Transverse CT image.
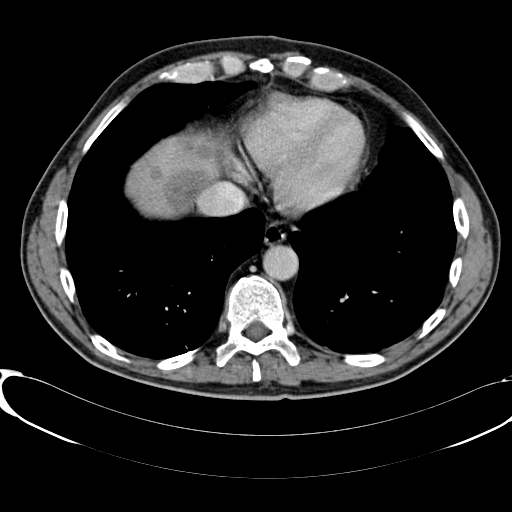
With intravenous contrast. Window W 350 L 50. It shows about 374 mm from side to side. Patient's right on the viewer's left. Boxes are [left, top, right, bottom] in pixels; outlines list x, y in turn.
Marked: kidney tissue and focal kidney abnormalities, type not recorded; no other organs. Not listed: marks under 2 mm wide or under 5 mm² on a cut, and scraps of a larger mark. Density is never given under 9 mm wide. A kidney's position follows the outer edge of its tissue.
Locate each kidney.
This slice is roughly 6 cm above the level of the kidneys and shows no kidney.
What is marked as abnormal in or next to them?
None.